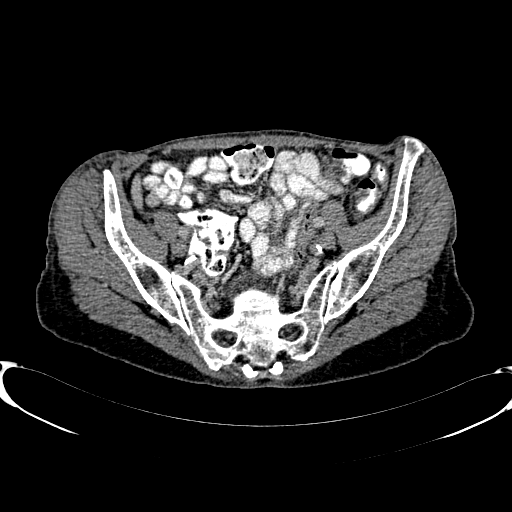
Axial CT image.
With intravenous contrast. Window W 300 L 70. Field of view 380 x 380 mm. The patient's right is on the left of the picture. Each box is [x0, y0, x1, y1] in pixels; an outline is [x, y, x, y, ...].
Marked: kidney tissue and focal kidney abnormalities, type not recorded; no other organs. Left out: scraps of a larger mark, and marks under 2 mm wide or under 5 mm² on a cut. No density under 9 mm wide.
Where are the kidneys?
This slice is about 8 cm below the level of the kidneys and shows no kidney.
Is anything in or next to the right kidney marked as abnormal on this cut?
No.
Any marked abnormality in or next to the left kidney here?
No.